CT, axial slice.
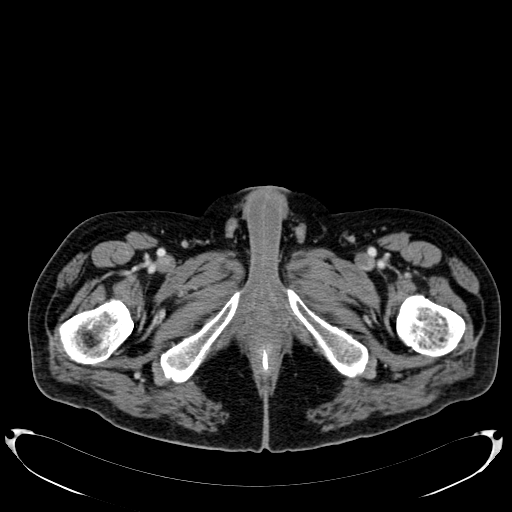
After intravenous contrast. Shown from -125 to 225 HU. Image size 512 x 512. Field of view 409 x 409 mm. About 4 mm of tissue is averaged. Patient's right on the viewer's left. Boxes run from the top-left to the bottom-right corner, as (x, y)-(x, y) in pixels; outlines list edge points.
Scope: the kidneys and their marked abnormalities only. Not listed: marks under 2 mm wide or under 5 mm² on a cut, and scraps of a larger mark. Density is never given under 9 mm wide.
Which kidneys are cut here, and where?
No kidney is on this slice, which lies about 24 cm below the level of the kidneys.
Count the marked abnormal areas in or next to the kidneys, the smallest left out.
None.